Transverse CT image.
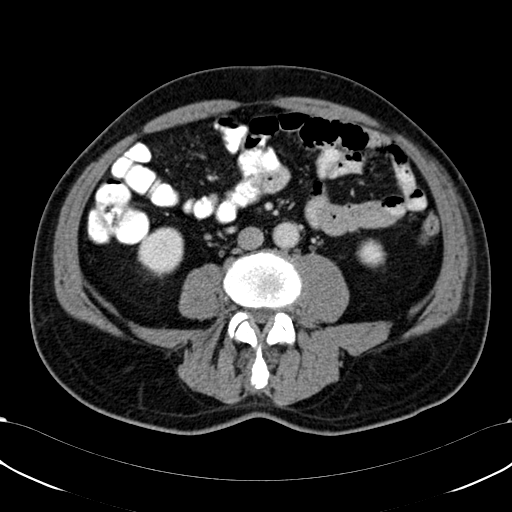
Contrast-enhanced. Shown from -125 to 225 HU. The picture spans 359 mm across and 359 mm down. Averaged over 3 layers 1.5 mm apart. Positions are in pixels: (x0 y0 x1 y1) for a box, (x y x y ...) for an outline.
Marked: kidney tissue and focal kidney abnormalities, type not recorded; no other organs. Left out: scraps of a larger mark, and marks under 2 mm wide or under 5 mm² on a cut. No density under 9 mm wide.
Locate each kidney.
Right kidney tissue: (136 226 186 277), at the level of its lower third. Left kidney (356 239 387 269), cut through its lower third.
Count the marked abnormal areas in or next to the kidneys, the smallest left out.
None.
No focal abnormality is marked in either kidney on this image.